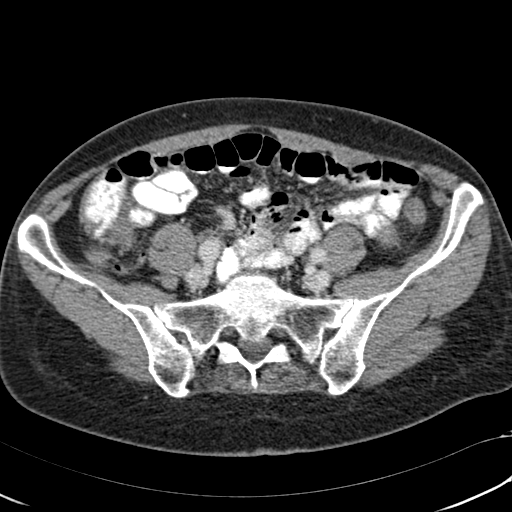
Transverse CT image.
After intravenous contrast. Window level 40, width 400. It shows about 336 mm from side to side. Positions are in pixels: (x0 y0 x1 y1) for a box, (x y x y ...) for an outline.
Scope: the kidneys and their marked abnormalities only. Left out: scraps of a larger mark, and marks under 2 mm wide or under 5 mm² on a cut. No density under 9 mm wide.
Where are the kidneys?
No kidney is on this slice, which lies about 6 cm below the level of the kidneys.
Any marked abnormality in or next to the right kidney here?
No.
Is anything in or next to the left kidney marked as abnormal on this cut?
No.